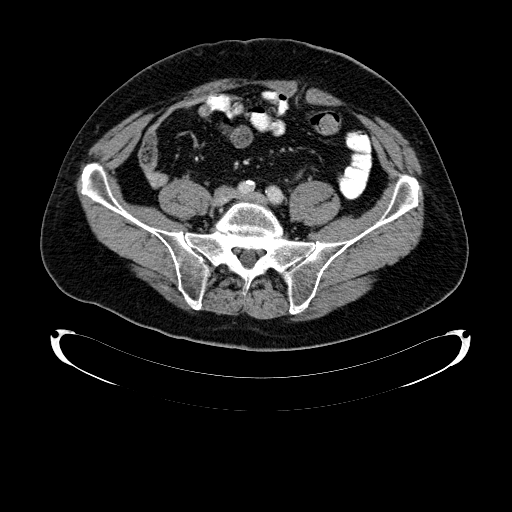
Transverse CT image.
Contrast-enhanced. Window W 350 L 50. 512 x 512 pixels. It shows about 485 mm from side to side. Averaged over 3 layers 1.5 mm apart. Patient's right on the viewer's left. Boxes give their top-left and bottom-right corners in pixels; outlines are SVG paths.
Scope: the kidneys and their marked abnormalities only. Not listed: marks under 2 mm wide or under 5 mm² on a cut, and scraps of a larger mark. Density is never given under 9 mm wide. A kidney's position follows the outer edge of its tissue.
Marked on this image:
No kidney is on this slice, which lies roughly 5 cm below the level of the kidneys.